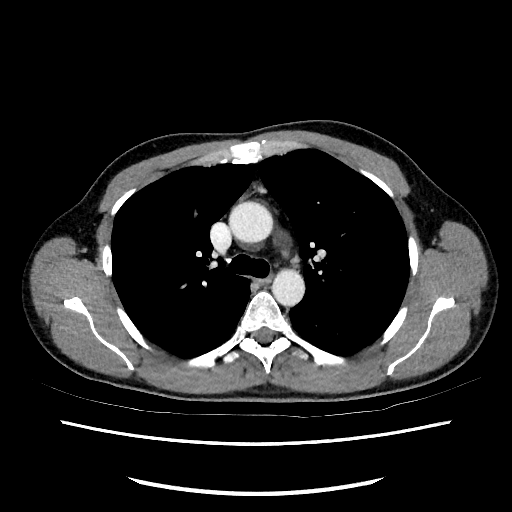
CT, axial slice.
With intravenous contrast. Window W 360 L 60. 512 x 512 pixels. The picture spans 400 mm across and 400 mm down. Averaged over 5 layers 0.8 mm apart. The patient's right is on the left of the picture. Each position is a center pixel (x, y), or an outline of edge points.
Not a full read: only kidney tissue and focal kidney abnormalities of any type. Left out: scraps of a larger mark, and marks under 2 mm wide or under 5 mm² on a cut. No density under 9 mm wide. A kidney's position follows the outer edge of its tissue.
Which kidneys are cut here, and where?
The slice lies above the level of the kidneys, by about 19 cm; no kidney tissue is cut.
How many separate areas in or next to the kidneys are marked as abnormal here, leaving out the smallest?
None.